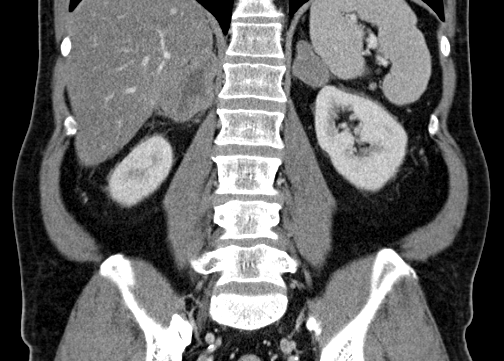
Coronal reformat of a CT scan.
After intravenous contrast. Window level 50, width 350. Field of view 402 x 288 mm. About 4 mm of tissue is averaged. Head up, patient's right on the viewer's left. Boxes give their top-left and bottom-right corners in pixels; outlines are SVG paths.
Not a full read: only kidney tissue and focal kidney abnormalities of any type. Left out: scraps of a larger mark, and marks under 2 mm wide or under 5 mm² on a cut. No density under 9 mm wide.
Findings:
Right kidney x1=108 y1=134 x2=175 y2=207. Left kidney tissue: x1=313 y1=84 x2=409 y2=193.
No focal abnormality is marked in either kidney on this image.